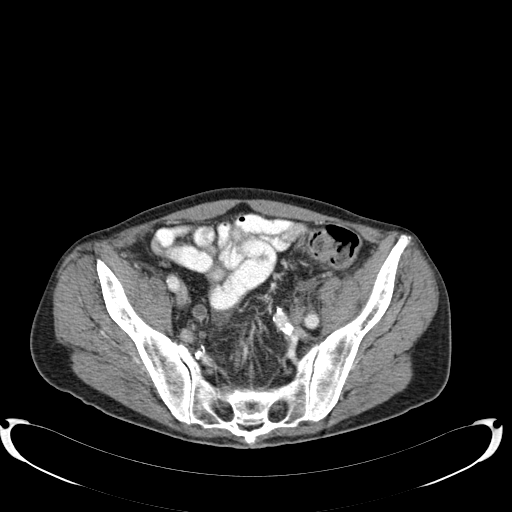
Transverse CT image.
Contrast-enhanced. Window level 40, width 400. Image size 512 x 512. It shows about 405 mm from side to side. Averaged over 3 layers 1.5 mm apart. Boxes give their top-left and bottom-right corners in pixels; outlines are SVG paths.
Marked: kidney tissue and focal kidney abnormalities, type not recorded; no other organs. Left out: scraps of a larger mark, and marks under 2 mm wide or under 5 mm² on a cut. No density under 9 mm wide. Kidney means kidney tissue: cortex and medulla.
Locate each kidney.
The slice lies below the level of the kidney, by roughly 9 cm; no kidney tissue is cut.
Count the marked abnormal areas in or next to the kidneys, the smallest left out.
None.